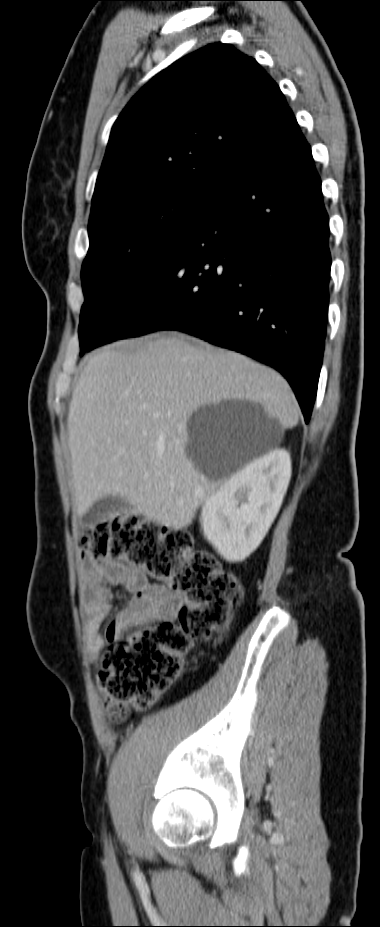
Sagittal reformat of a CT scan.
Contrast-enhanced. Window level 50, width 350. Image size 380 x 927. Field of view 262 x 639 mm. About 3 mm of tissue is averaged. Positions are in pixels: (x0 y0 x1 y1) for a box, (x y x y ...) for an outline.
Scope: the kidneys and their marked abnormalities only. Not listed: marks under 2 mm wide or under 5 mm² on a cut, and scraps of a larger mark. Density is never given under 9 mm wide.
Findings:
Right kidney tissue: outline (278 449 285 450 290 455 291 460 291 476 287 486 287 491 283 497 280 507 274 520 256 550 253 551 243 560 228 561 216 552 216 548 205 537 206 534 201 520 202 511 213 494 219 488 226 485 230 479 233 478 243 467 256 459 268 454 271 451).
No focal abnormality is marked in the right kidney on this image.